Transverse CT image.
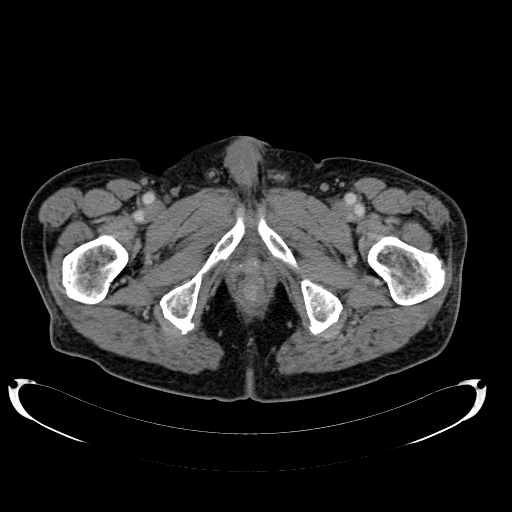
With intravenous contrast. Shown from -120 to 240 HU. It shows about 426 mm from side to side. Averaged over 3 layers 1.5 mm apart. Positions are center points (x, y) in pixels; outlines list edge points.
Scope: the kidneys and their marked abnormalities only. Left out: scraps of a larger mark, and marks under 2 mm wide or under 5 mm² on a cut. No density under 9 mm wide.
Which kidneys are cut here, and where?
This slice is about 21 cm below the level of the kidneys and shows no kidney.
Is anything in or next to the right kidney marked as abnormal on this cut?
No.
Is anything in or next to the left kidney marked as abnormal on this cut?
No.